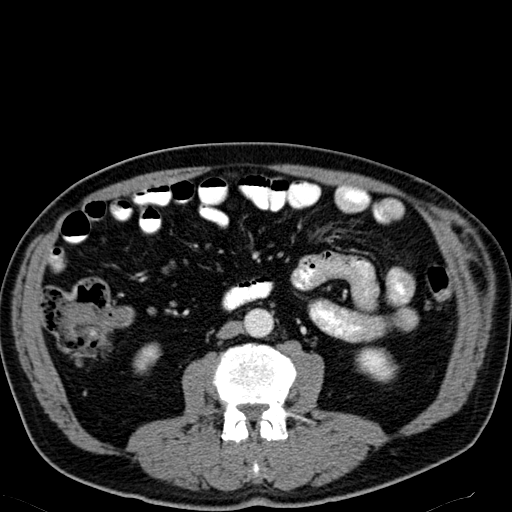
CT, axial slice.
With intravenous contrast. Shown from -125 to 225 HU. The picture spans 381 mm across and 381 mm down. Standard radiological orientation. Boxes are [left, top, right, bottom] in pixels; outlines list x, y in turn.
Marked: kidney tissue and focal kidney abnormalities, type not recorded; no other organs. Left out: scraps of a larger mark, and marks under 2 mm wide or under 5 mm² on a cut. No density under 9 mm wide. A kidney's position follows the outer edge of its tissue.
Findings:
The right renal parenchyma is at [132, 341, 162, 374], cut through its lower pole. Left kidney tissue: [355, 346, 400, 384], cut through its lower pole.
No focal abnormality is marked in either kidney on this image.